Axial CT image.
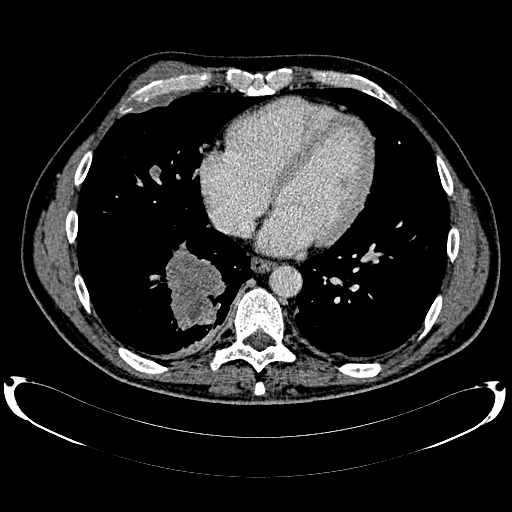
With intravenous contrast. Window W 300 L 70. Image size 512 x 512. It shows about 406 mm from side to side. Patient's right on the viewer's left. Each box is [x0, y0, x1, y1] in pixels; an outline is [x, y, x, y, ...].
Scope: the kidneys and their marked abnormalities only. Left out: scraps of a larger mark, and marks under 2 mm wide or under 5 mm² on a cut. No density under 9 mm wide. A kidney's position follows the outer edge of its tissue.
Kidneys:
The slice lies above the level of the kidneys, by about 9 cm; no kidney tissue is cut.